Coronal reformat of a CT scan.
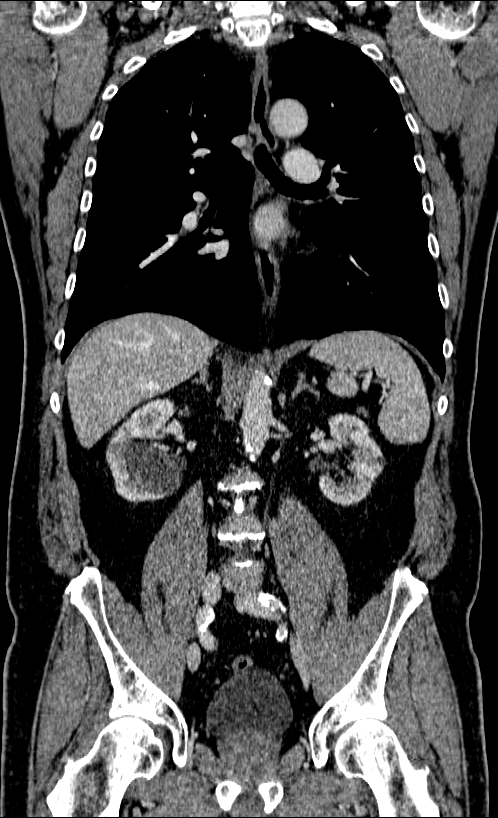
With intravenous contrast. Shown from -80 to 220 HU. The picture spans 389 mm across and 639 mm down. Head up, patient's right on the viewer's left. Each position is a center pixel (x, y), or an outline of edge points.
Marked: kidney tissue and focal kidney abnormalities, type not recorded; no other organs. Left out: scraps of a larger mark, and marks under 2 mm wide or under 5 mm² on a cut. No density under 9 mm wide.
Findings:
Right kidney tissue: outline (157, 399) (169, 399) (175, 412) (157, 432) (157, 435) (154, 438) (142, 438) (125, 453) (124, 459) (130, 467) (130, 469) (134, 471) (134, 477) (137, 478) (147, 489) (154, 494) (166, 494) (164, 497) (158, 497) (156, 499) (149, 499) (141, 503) (134, 503) (121, 495) (115, 488) (115, 481) (111, 471) (114, 467) (112, 464) (109, 463) (106, 459) (107, 449) (111, 439) (117, 436) (119, 433) (117, 429) (129, 418) (132, 413) (140, 409) (144, 405). Left kidney tissue: outline (335, 413) (345, 413) (348, 415) (352, 415) (363, 422) (369, 434) (376, 441) (381, 451) (381, 455) (377, 458) (376, 461) (382, 469) (374, 470) (374, 472) (379, 475) (375, 481) (372, 490) (363, 501) (361, 501) (357, 505) (351, 505) (349, 507) (335, 505) (332, 501) (325, 497) (320, 487) (320, 476) (325, 476) (327, 474) (338, 482) (344, 482) (351, 474) (354, 465) (354, 447) (352, 443) (349, 442) (347, 444) (340, 444) (331, 436) (330, 420).
The right kidney has an abnormality of 6 x 4 mm, at center (110, 466).
The right kidney has an abnormality of 7 x 5 mm, lateral part, at center (115, 434).
50 x 35 mm abnormality of the right kidney, medial part, outline (138, 441) (155, 442) (155, 447) (160, 447) (168, 451) (169, 456) (174, 459) (182, 476) (181, 484) (175, 492) (172, 494) (152, 494) (142, 486) (135, 478) (133, 478) (134, 472) (130, 470) (130, 468) (125, 463) (124, 455) (125, 452); attenuation near 15 HU, darker than the nearby kidney tissue (about 80 HU).
Abnormality of the left kidney, lateral part, 5 x 4 mm, at center (367, 479).
6 x 5 mm abnormality of the left kidney, at center (377, 471).
Left renal abnormality, at center (381, 461); seen only at its margin on this cut.